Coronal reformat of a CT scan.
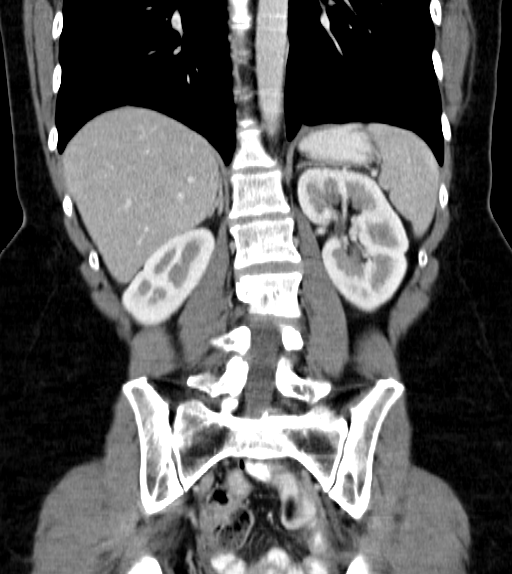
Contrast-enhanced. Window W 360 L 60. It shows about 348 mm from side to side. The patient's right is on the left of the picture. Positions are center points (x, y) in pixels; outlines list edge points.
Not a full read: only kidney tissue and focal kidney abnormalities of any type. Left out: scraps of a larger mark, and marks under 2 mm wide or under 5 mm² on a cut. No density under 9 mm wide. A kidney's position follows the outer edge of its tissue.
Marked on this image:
Right kidney tissue: outline (199, 227) (205, 227) (211, 232) (214, 236) (215, 246) (212, 256) (207, 264) (207, 267) (199, 284) (186, 298) (181, 306) (172, 315) (162, 322) (157, 324) (142, 324) (138, 322) (127, 310) (122, 300) (127, 287) (136, 277) (137, 274) (144, 268) (145, 262) (154, 252) (172, 238) (185, 234). Left kidney tissue: outline (311, 168) (354, 171) (359, 174) (366, 175) (380, 188) (384, 197) (401, 221) (406, 231) (409, 242) (407, 251) (405, 253) (407, 261) (406, 273) (394, 295) (385, 303) (375, 309) (364, 311) (343, 297) (329, 274) (323, 260) (323, 249) (325, 243) (326, 241) (332, 238) (336, 238) (350, 255) (358, 253) (361, 259) (366, 263) (372, 259) (368, 255) (366, 247) (359, 239) (360, 231) (355, 227) (351, 227) (351, 217) (357, 214) (360, 211) (351, 205) (349, 202) (344, 203) (342, 198) (341, 197) (334, 205) (334, 209) (336, 212) (336, 217) (334, 219) (327, 224) (313, 223) (306, 216) (298, 199) (299, 179) (306, 170).
No focal abnormality is marked in either kidney on this image.